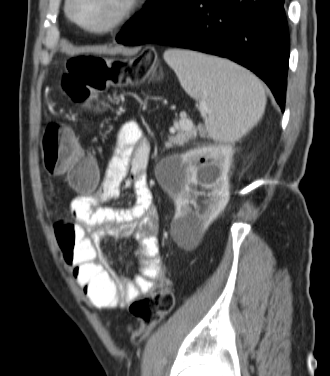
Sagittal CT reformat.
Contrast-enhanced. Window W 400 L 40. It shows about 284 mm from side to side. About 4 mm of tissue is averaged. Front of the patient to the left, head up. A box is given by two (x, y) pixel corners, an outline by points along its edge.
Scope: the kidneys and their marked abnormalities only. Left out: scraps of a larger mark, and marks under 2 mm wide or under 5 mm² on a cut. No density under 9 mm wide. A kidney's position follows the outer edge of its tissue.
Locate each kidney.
Left kidney tissue: outline (212, 144) (227, 145) (231, 148) (231, 153) (233, 157) (233, 160) (230, 163) (231, 200) (228, 206) (203, 234) (204, 221) (199, 218) (196, 214) (179, 216) (172, 220) (175, 211) (175, 205) (173, 199) (177, 198) (183, 191) (185, 186) (185, 178) (188, 175) (189, 170) (189, 167) (186, 164) (181, 165) (182, 159) (179, 157) (179, 154) (187, 153) (193, 148) (205, 147).
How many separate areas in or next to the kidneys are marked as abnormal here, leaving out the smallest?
Four.
The left kidney has a focal abnormality of 38 by 31 mm, anterior part, outline (172, 154) (176, 154) (181, 157) (182, 158) (181, 163) (183, 165) (185, 163) (188, 164) (190, 170) (188, 172) (189, 176) (185, 180) (185, 188) (178, 198) (170, 198) (168, 196) (160, 186) (154, 173) (156, 164) (160, 160) (167, 158); mean about 20 HU, near water density.
The left kidney has a focal abnormality of 34 by 30 mm, anterior lower pole, outline (188, 214) (197, 214) (200, 218) (204, 220) (204, 231) (202, 240) (198, 247) (193, 252) (185, 252) (181, 249) (173, 241) (170, 231) (171, 222) (175, 218) (178, 216) (185, 216); attenuation near 20 HU, darker than the nearby kidney tissue (about 65 HU).
The left kidney has a focal abnormality of 8 by 6 mm, at (187, 182)-(198, 191).
22 by 18 mm focal abnormality of the left kidney, outline (211, 164) (215, 164) (220, 169) (220, 178) (215, 183) (210, 185) (205, 185) (202, 183) (197, 183) (196, 179) (197, 169) (204, 165) (210, 165); average density 10 HU, close to water in density.